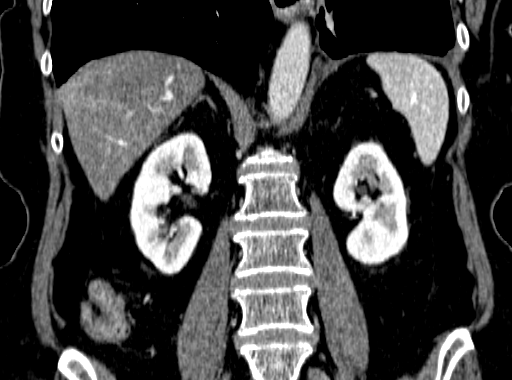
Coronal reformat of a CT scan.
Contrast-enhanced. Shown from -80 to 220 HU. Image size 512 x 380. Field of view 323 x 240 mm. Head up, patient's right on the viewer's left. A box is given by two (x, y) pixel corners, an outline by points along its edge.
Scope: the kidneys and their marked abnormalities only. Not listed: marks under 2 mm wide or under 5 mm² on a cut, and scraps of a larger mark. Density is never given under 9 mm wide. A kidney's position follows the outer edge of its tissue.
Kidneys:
Right kidney (130, 134)-(213, 275). Left kidney tissue: (332, 138)-(410, 266).
No focal abnormality is recorded in either kidney on this cut.